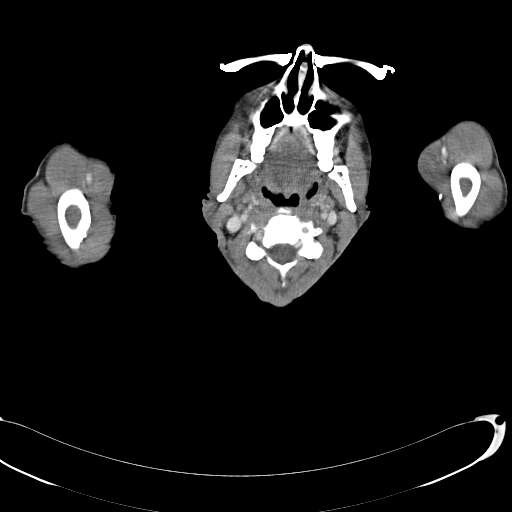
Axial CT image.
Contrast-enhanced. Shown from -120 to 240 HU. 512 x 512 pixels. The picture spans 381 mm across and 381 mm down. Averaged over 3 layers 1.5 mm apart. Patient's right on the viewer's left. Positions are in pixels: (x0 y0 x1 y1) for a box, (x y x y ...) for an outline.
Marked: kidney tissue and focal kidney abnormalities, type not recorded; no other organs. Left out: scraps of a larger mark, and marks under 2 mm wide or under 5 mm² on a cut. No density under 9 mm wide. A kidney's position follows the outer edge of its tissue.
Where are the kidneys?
This slice is roughly 40 cm above the level of the kidney and shows no kidney.
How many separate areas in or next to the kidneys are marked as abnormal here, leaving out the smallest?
None.